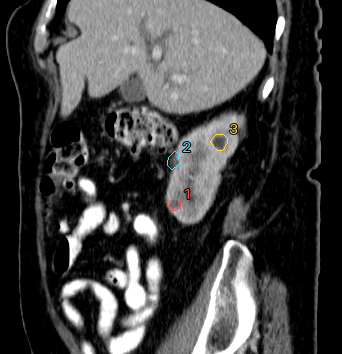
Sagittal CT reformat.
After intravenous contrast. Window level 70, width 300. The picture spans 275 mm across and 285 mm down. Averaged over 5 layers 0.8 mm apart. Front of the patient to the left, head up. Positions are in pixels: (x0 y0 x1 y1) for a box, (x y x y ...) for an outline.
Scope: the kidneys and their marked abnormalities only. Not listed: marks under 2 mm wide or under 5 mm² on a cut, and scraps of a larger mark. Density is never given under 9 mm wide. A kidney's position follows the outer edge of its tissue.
Right kidney tissue: outline (228 114 236 114 238 116 243 117 242 126 236 132 236 147 226 162 219 185 214 194 213 201 204 217 200 222 196 224 182 224 169 211 166 203 166 194 169 181 173 169 179 162 177 160 177 151 180 141 191 131 201 126 207 125 211 121).
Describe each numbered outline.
1. The right kidney has an abnormality of 8 x 7 mm, anterior lower pole.
2. Abnormality of the right kidney, anterior part, 12 x 8 mm.
3. Abnormality of the right kidney, posterior part, 11 x 11 mm, attenuation near 10 HU, close to water in density, hypodense to the adjacent parenchyma (115 HU).
Marked but not outlined on the picture:
Right renal abnormality, at (235 126 248 141); only its edge is cut here.